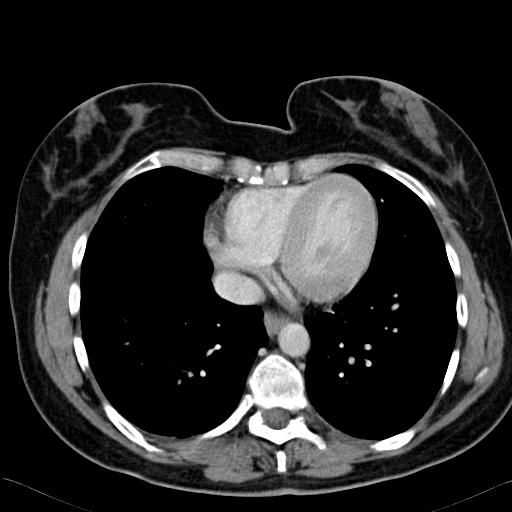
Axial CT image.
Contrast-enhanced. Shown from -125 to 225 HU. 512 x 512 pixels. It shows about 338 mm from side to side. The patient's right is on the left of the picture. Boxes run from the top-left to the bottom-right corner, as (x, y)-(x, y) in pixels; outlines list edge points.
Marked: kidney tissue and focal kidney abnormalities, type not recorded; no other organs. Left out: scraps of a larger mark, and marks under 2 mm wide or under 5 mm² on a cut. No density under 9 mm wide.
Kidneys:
The slice lies above the level of the kidneys, by about 6 cm; no kidney tissue is cut.